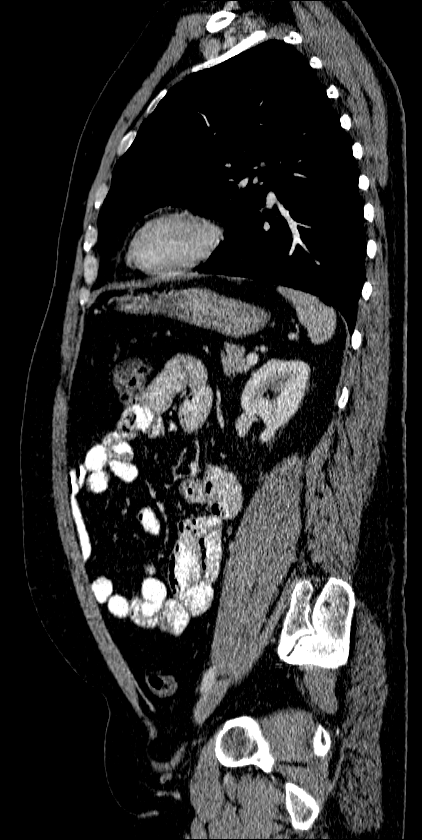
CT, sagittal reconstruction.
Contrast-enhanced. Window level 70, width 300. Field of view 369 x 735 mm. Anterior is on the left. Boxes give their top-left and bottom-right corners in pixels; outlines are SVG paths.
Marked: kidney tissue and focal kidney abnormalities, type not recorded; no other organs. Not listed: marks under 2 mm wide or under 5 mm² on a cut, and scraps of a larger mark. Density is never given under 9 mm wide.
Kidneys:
Left kidney tissue: outline M273 358H277L279 360H285L287 362H289L291 360H300L306 363L309 369V377L307 384L305 385L304 394L293 417L288 420L272 436L269 441L262 442L260 440L263 434L264 429L262 425V420L256 415L250 413L243 408L242 396L247 385V382L251 377L263 365Z.
The left kidney shows no marked lesion here.